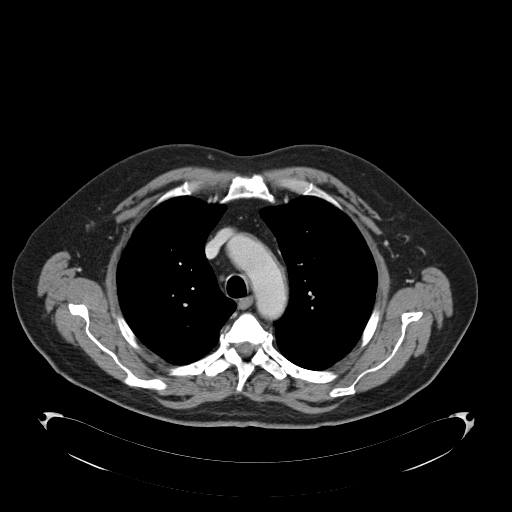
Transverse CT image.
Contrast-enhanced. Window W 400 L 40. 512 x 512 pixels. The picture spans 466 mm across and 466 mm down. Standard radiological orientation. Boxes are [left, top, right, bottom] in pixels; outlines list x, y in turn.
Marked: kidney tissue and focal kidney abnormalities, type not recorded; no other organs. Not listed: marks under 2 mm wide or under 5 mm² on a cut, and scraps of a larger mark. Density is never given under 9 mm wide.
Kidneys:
This slice is about 24 cm above the level of the kidneys and shows no kidney.